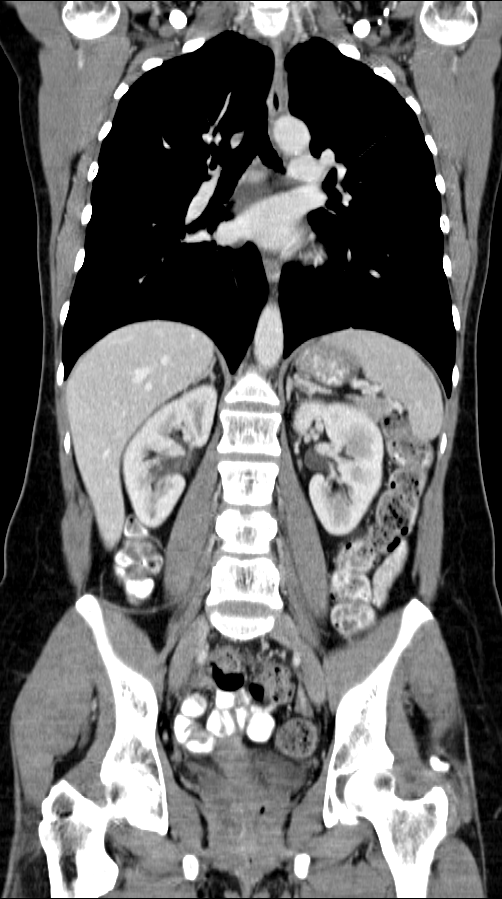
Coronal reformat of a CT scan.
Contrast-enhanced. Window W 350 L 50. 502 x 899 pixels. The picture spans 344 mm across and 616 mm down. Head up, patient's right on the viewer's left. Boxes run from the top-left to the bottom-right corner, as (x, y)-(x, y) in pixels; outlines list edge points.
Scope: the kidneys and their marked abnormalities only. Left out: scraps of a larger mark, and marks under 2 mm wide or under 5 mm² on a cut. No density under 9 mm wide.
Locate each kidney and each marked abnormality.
Right kidney tissue: (122, 383)-(219, 531). Left kidney tissue: (292, 399)-(385, 538).
No focal abnormality is marked in either kidney on this image.